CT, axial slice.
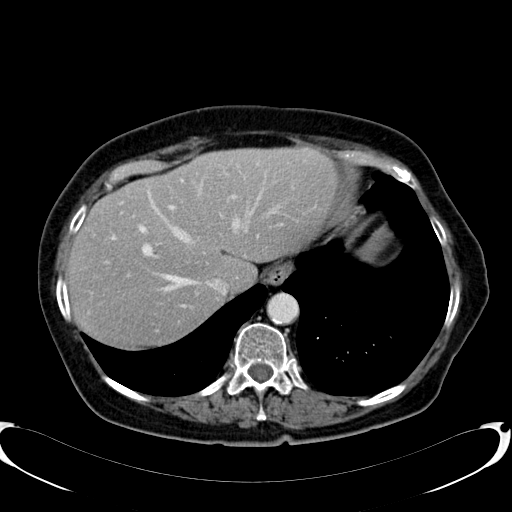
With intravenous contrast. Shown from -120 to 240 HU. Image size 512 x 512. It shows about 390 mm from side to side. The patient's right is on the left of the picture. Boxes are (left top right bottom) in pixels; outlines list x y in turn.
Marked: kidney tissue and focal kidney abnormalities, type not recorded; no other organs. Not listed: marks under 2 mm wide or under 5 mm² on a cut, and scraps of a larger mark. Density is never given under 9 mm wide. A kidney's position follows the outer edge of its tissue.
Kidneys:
This slice is about 3 cm above the level of the kidney and shows no kidney.